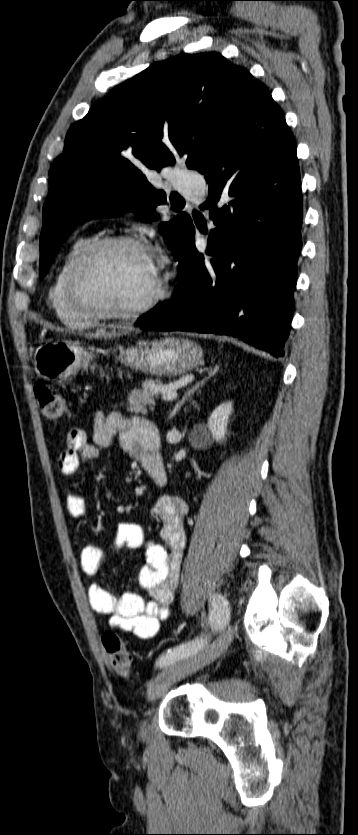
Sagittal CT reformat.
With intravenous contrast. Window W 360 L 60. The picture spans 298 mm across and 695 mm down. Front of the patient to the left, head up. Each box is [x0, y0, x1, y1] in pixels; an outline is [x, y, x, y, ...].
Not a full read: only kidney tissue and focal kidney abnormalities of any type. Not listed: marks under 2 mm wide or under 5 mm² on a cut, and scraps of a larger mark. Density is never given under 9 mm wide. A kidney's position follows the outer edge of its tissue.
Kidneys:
Left kidney tissue: outline [223, 404, 232, 404, 231, 416, 228, 421, 228, 429, 226, 430, 221, 438, 214, 440, 213, 434, 208, 428, 207, 421, 213, 411, 217, 407, 221, 406].
- 24 x 21 mm focal lesion of the left kidney, anterior part, at [186, 423, 215, 452]; mean about 10 HU, near water density.